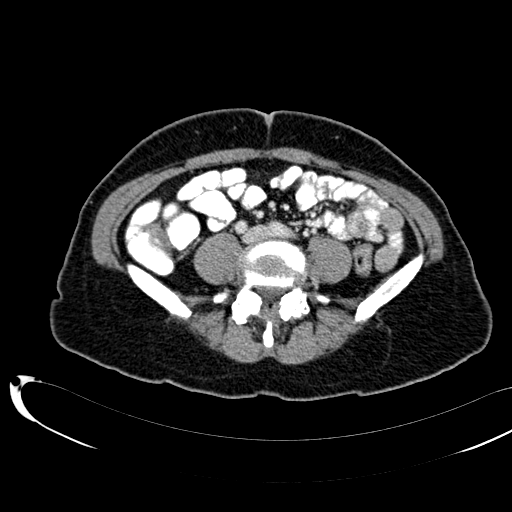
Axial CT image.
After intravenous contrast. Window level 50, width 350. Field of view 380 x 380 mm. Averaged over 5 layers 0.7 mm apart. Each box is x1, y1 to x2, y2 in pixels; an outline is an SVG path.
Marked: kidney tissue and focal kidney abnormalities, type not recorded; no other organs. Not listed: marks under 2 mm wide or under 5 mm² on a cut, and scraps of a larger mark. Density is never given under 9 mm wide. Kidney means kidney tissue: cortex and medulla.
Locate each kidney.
This slice is about 3 cm below the level of the kidneys and shows no kidney.
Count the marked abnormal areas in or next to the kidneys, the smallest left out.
None.